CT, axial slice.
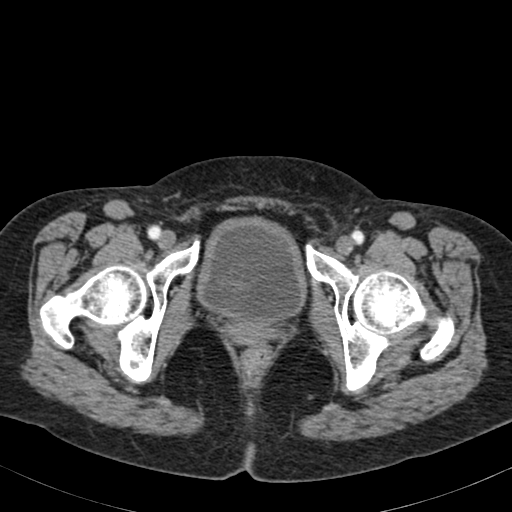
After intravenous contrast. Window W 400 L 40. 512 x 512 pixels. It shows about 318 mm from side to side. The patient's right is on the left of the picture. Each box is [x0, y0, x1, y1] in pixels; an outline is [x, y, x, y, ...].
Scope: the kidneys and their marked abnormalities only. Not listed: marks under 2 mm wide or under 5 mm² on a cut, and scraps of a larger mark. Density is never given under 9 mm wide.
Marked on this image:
No kidney is on this slice, which lies about 20 cm below the level of the kidneys.